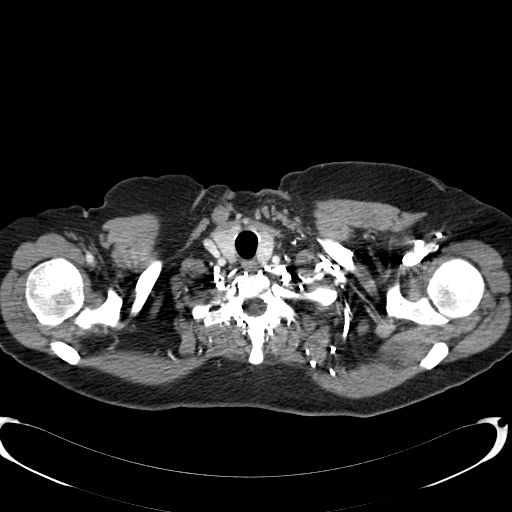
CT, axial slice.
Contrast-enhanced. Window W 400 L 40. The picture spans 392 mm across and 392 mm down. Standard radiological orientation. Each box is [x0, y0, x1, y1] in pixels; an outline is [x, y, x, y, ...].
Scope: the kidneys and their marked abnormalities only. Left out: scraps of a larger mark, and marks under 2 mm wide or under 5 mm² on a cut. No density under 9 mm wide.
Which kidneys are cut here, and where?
The slice lies above the level of the kidneys, by roughly 28 cm; no kidney tissue is cut.
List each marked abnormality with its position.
None.